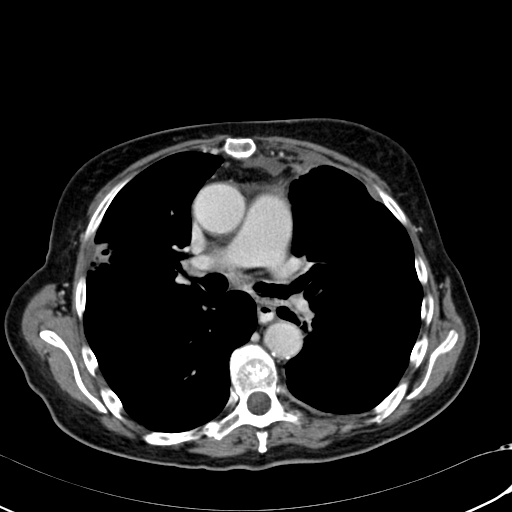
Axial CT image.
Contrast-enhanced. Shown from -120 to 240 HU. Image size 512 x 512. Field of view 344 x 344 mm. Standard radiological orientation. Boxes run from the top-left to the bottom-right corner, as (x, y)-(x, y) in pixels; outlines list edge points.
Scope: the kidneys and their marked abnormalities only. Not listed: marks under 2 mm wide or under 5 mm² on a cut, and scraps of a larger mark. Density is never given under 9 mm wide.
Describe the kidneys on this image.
No kidney is on this slice, which lies roughly 13 cm above the level of the kidneys.